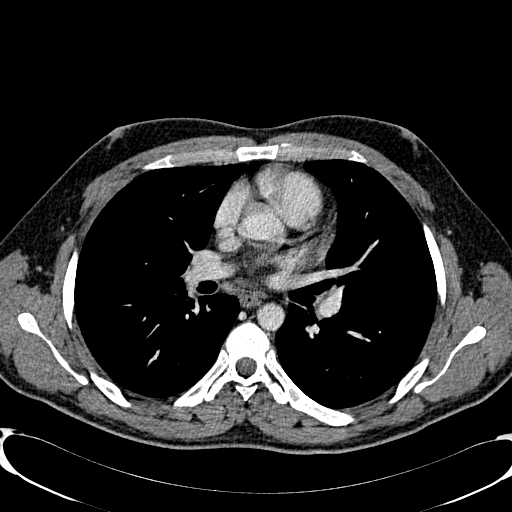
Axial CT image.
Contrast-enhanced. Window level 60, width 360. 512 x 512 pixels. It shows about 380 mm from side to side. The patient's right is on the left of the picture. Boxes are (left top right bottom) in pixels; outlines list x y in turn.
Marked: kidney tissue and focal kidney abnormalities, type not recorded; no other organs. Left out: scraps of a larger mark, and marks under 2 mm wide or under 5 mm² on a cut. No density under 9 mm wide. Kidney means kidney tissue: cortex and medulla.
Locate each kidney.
This slice is about 13 cm above the level of the kidneys and shows no kidney.
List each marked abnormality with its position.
None.